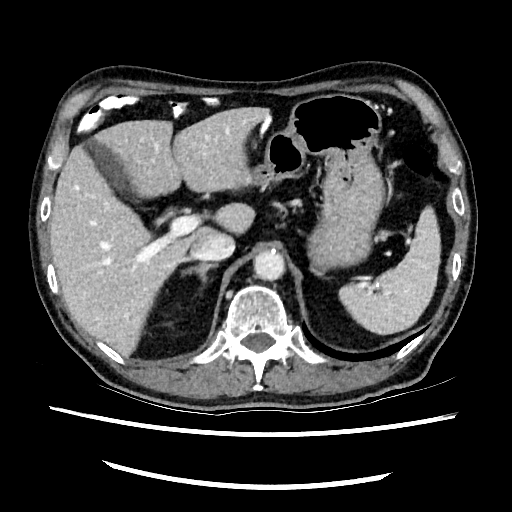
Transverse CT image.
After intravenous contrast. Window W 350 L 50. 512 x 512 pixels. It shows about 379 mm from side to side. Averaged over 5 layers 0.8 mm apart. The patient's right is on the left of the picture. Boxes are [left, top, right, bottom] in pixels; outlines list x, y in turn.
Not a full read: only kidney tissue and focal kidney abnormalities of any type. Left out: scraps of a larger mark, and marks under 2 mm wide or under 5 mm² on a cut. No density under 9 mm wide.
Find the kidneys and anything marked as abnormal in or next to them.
The slice lies above the level of the kidneys, by less than 3 cm; no kidney tissue is cut.